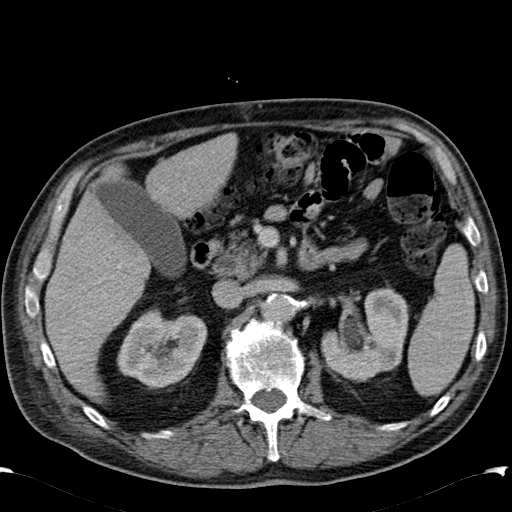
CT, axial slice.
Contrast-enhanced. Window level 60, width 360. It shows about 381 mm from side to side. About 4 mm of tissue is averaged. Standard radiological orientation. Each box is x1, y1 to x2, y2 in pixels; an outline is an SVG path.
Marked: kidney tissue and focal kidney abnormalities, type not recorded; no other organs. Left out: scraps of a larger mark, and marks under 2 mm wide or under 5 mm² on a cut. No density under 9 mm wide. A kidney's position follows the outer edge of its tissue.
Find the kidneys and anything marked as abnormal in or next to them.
Right kidney tissue: outline M153 309H158L161 312V316L163 318H166L162 320V321H175L179 316L194 315L204 322L207 330L205 346L188 375L180 381L163 388H152L134 377L123 375L118 367L117 361L120 349L124 342V338L129 329L141 315Z. Left kidney tissue: outline M380 289H387L396 292L404 299L407 305L408 325L404 343V351L400 363L397 367H395L392 370L380 373L370 379L353 380L350 378H345L333 371L326 364V361L322 356L321 341L327 332L333 331L335 332L338 339L343 343L345 350L348 352L365 353L373 350L376 346L375 341L372 337L370 330L367 327V318L364 309V300L370 293Z.
No focal lesion is recorded in the right kidney on this cut.